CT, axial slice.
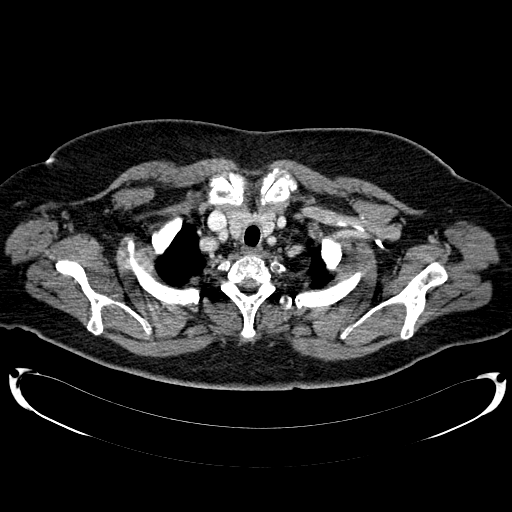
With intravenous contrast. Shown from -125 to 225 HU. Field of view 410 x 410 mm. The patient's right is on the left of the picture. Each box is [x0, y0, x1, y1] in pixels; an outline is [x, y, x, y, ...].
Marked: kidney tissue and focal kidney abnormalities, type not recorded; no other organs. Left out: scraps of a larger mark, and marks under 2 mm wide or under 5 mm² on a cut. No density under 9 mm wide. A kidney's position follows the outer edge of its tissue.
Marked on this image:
This slice is roughly 30 cm above the level of the kidney and shows no kidney.